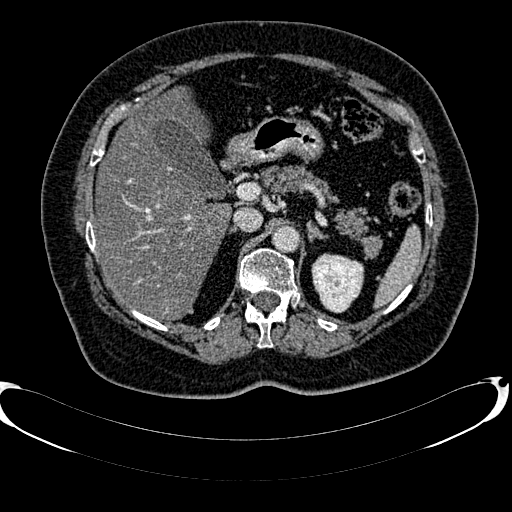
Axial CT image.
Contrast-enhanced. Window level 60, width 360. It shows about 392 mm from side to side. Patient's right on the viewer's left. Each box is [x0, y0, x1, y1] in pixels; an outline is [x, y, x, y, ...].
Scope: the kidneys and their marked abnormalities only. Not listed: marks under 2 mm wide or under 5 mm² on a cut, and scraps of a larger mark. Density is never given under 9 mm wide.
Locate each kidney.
No right kidney on this image. Left kidney [310, 253, 366, 315]; the slice crosses its upper pole.
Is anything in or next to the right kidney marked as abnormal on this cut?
No.
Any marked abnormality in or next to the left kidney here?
No. No focal abnormality is marked in the left kidney on this image.